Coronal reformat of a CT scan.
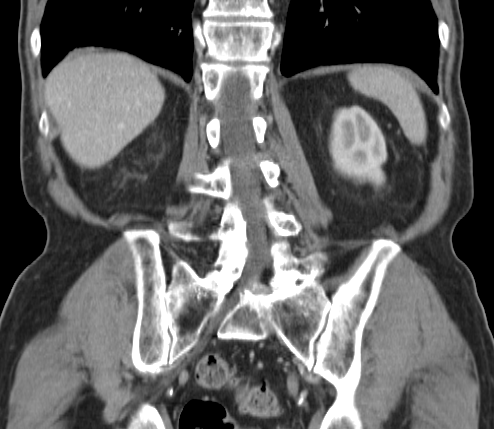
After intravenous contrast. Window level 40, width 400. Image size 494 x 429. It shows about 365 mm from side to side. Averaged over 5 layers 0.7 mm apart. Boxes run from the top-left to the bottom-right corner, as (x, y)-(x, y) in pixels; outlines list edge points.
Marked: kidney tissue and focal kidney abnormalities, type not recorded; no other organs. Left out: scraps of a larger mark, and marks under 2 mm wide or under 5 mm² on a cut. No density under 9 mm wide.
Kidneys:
The right kidney is not seen on this cut. Left kidney tissue: outline (351, 106) (360, 106) (364, 108) (375, 120) (385, 137) (387, 160) (382, 167) (382, 170) (384, 173) (384, 181) (382, 185) (376, 185) (372, 181) (368, 181) (366, 179) (357, 179) (355, 177) (349, 177) (339, 172) (335, 168) (330, 148) (334, 118) (336, 113) (340, 109).
The left kidney shows no marked abnormality here.